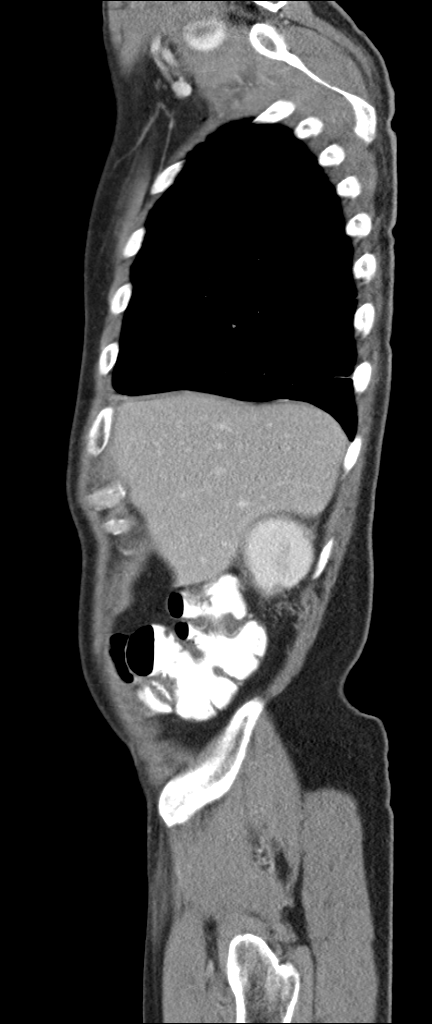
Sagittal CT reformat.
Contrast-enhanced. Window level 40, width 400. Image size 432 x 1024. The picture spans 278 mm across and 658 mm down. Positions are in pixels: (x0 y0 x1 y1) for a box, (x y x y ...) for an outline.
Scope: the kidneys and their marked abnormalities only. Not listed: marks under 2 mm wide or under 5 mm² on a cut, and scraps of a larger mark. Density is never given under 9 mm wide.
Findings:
Right kidney tissue: outline (269 519 293 520 302 528 304 538 310 542 311 549 310 569 301 580 291 587 286 587 272 591 264 590 255 578 252 567 252 561 248 555 245 542 250 530 253 527).
9 by 7 mm focal lesion of the right kidney, posterior part, at (301 526 315 541).